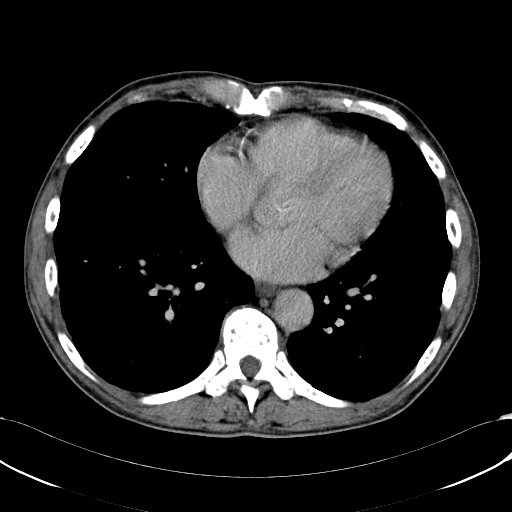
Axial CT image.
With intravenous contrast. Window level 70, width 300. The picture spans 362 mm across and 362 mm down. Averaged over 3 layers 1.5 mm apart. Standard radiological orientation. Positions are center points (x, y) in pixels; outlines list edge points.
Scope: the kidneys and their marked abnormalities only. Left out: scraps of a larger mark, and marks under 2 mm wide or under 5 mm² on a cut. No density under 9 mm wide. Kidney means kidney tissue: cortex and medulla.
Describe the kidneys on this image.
This slice is roughly 9 cm above the level of the kidneys and shows no kidney.